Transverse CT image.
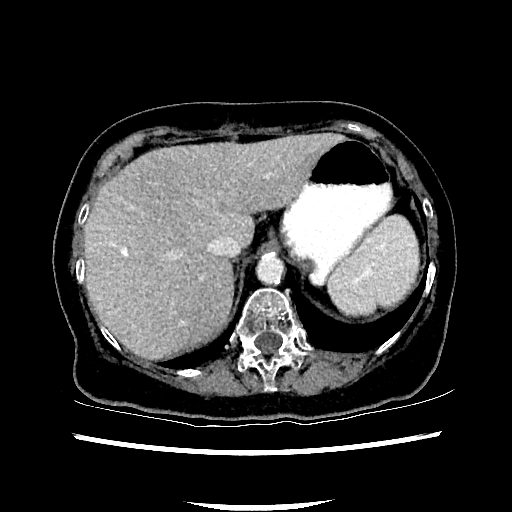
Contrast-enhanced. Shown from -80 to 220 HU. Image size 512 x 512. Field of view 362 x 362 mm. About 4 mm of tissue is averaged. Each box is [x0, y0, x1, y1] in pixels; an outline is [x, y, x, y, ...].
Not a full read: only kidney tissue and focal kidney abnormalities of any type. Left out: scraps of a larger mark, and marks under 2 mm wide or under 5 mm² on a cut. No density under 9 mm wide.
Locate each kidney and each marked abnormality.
This slice is roughly 3 cm above the level of the kidneys and shows no kidney.